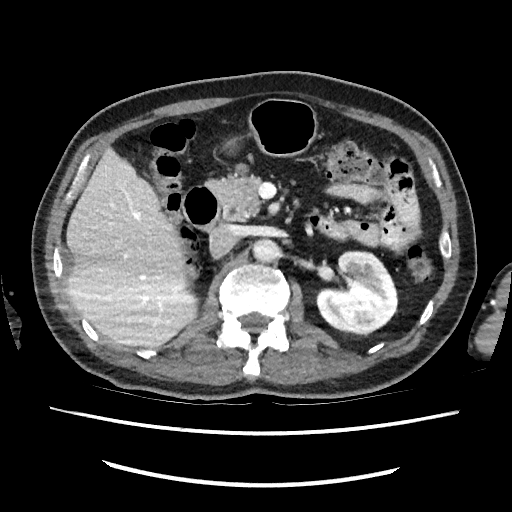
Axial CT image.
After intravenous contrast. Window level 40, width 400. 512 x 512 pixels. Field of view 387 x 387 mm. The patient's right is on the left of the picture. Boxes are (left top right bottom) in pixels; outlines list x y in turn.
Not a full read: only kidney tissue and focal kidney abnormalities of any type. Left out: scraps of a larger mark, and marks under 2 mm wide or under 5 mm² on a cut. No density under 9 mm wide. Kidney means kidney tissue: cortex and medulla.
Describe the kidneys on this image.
There is no right kidney. Left kidney tissue: (316 249 399 336); the slice crosses its interpolar region.
No focal lesion is recorded in the left kidney on this cut.